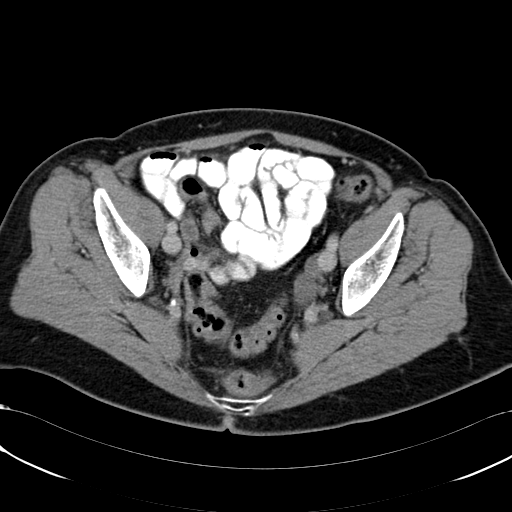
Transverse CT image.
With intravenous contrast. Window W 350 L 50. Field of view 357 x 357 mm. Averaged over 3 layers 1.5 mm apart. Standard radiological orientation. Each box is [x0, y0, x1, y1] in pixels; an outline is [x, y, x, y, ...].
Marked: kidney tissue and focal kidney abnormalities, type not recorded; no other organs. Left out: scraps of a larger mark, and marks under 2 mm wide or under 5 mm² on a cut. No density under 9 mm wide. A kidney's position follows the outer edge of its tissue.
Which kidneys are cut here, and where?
No kidney is on this slice, which lies roughly 9 cm below the level of the kidneys.
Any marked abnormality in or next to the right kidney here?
No.
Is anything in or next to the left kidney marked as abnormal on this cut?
No.